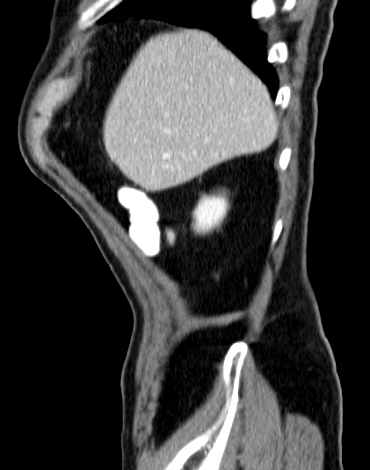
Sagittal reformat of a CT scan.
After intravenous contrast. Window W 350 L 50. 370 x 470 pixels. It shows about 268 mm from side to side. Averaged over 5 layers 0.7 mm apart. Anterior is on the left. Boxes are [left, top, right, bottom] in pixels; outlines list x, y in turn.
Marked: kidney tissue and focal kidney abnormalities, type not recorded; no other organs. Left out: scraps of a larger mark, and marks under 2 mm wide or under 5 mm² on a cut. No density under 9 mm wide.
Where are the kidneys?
Right kidney tissue: [193, 195, 230, 234].
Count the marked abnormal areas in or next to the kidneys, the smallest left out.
None.
No focal abnormality is marked in the right kidney on this image.